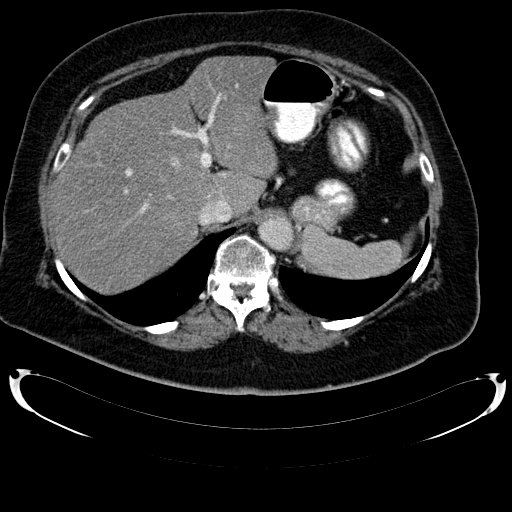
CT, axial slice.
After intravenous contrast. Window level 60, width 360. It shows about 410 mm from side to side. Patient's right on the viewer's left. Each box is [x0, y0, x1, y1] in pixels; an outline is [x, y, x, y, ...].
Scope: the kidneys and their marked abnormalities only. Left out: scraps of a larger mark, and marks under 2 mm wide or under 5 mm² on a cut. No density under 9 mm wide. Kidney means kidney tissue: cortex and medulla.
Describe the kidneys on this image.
No kidney is on this slice, which lies about 5 cm above the level of the kidney.